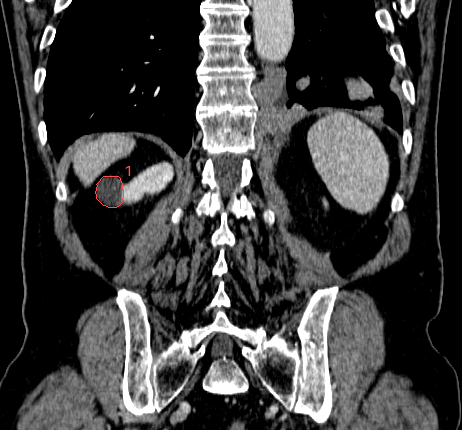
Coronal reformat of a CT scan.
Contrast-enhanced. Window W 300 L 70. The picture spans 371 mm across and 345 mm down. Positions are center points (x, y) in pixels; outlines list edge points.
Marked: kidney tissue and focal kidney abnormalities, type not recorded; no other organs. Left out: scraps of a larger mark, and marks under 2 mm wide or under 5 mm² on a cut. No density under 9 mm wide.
Right kidney tissue: outline (164, 163) (170, 164) (173, 167) (174, 176) (160, 191) (149, 196) (146, 196) (135, 202) (125, 202) (122, 206) (119, 205) (122, 196) (122, 190) (119, 178) (122, 179) (125, 185) (127, 185) (133, 182) (133, 179) (137, 174) (147, 170) (156, 164). Left kidney tissue: center (326, 203).
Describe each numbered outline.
1. 24 x 22 mm focal lesion of the right kidney, lateral part, mean about 10 HU, close to water in density.